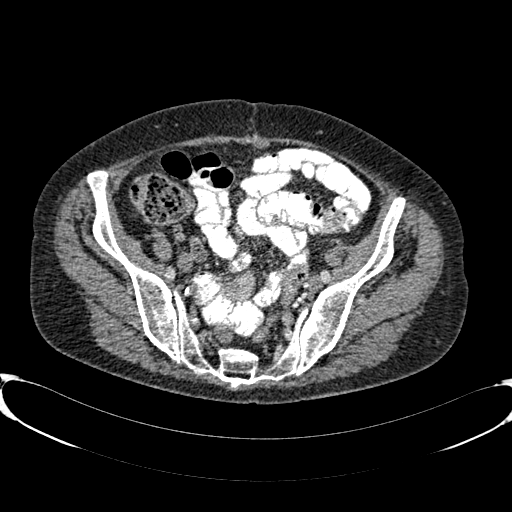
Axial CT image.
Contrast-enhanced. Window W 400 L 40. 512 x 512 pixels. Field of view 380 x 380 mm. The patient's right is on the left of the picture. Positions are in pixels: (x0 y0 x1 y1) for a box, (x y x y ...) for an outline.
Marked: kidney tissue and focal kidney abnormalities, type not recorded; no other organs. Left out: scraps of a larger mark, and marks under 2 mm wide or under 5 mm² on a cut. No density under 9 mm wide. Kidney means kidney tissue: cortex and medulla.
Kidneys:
The slice lies below the level of the kidney, by about 6 cm; no kidney tissue is cut.